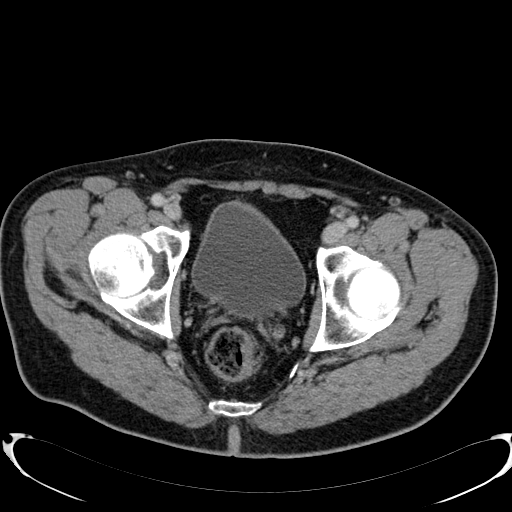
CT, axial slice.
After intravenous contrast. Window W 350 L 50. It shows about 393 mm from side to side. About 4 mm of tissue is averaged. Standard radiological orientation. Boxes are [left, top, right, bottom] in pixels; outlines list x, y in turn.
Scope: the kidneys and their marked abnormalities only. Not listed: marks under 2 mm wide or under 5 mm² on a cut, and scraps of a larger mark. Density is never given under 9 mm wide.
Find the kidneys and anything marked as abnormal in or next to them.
This slice is roughly 16 cm below the level of the kidneys and shows no kidney.